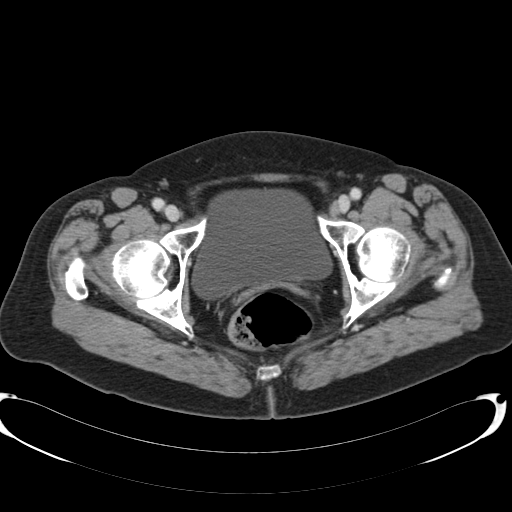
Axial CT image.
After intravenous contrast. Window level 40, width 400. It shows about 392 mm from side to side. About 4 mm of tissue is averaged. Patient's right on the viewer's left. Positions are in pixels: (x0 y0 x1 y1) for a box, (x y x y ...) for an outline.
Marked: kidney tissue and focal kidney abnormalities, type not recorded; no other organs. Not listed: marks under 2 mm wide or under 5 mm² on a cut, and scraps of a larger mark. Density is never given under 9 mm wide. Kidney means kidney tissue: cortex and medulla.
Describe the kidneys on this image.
No kidney is on this slice, which lies roughly 16 cm below the level of the kidneys.